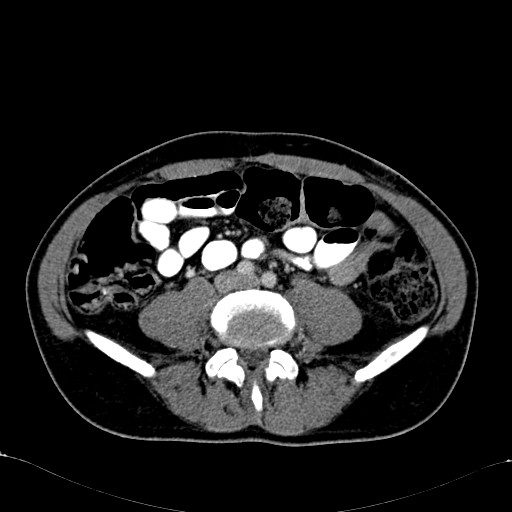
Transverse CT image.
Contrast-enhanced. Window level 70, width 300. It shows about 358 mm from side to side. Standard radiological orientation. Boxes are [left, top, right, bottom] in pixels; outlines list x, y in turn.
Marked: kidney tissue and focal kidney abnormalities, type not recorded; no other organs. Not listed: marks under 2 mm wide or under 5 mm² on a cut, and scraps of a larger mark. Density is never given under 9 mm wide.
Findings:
This slice is less than 3 cm below the level of the kidney and shows no kidney.